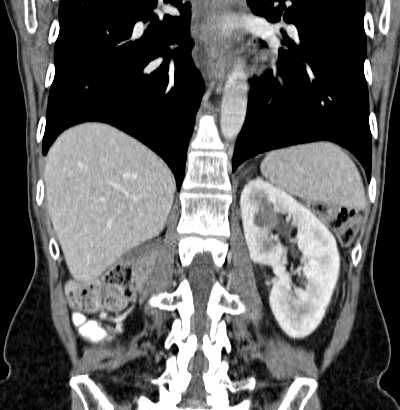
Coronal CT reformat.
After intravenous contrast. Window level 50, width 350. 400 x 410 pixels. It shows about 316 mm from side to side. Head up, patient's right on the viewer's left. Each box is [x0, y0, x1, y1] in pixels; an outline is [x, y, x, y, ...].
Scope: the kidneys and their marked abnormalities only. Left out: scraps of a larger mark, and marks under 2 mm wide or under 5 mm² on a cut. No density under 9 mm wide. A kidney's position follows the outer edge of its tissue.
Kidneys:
The right kidney is absent. Left kidney [238, 176, 342, 340].
| Finding | Site and notes | Size | Density | Location |
|---|---|---|---|---|
| focal lesion, left kidney | medial upper pole | 13 x 12 mm | about 30 HU inside, hypodense to the adjacent parenchyma (120 HU) | [252, 210, 270, 229] |